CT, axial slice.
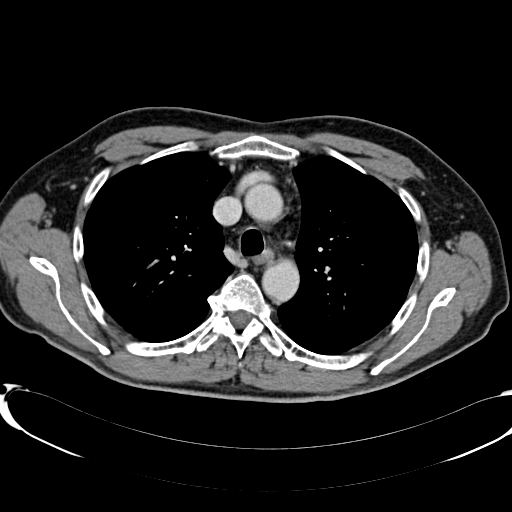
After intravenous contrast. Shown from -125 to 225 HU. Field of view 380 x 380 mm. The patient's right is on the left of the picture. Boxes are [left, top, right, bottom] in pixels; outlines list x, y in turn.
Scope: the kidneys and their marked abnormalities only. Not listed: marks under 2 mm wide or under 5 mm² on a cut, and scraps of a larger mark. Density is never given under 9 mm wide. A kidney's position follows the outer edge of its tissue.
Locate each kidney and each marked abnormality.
This slice is about 24 cm above the level of the kidney and shows no kidney.